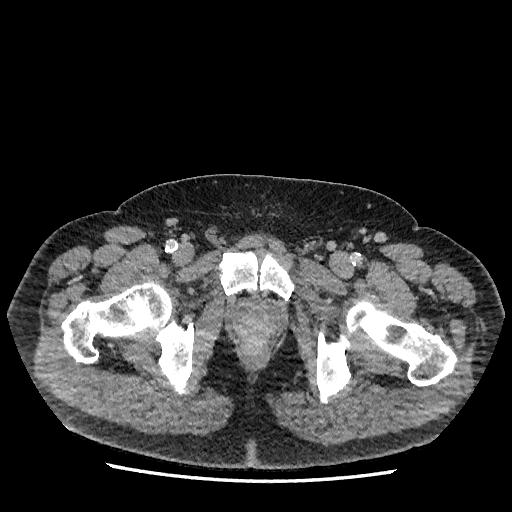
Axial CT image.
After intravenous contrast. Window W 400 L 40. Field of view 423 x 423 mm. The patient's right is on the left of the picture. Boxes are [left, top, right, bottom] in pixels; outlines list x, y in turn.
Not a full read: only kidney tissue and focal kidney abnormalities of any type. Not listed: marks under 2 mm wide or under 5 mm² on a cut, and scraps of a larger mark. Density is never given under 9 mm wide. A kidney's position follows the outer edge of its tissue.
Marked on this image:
No kidney is on this slice, which lies roughly 16 cm below the level of the kidneys.